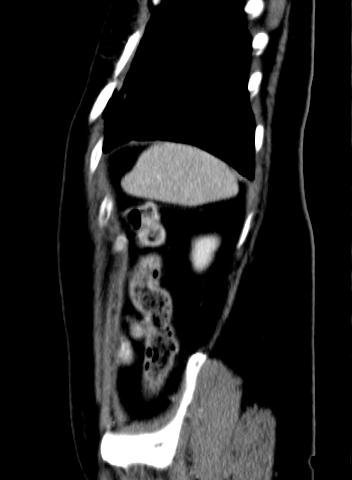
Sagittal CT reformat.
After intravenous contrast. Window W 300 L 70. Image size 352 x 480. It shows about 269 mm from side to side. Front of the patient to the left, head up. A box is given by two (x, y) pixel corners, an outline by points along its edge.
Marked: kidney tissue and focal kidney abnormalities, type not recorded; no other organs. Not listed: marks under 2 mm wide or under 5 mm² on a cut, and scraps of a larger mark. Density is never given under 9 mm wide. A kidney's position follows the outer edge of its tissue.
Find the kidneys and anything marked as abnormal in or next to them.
Left kidney (190, 235)-(221, 272).
No abnormality is recorded in the left kidney on this cut.